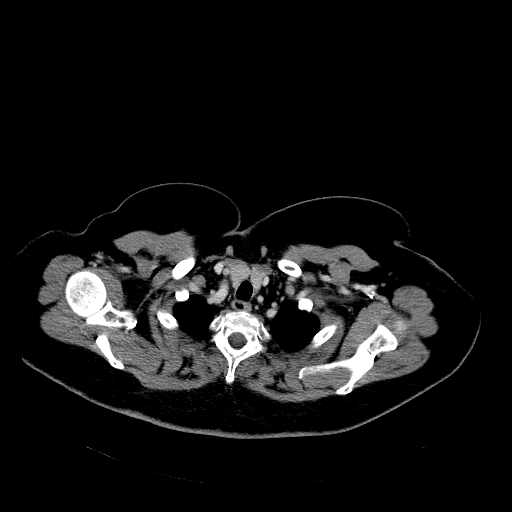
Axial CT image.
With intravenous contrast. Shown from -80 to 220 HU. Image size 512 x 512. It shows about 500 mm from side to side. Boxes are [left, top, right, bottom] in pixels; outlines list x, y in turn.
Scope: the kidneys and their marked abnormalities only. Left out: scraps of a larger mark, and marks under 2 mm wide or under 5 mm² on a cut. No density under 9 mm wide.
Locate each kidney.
This slice is about 24 cm above the level of the kidneys and shows no kidney.
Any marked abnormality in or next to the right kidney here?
No.
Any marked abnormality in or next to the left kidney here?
No.